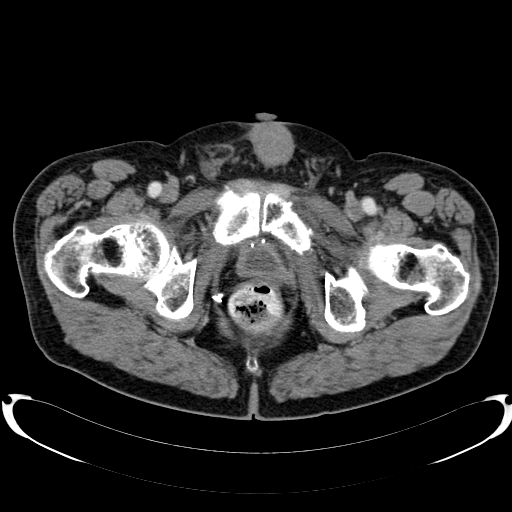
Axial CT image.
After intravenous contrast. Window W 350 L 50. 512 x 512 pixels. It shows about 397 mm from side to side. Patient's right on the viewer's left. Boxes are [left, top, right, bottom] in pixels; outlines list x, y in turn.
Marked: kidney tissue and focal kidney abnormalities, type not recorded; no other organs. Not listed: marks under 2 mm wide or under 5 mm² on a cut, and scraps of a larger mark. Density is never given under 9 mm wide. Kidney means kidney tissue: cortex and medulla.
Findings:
No kidney is on this slice, which lies about 19 cm below the level of the kidneys.